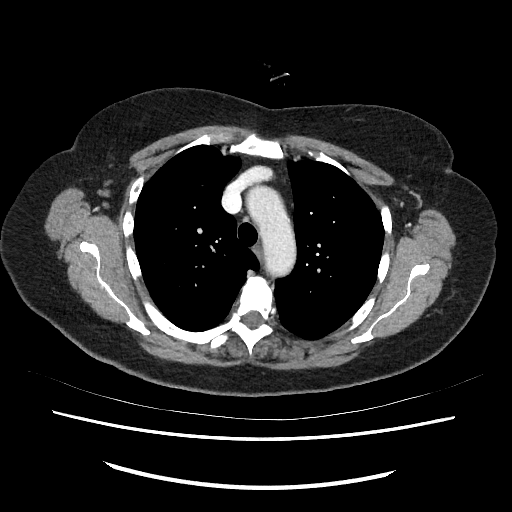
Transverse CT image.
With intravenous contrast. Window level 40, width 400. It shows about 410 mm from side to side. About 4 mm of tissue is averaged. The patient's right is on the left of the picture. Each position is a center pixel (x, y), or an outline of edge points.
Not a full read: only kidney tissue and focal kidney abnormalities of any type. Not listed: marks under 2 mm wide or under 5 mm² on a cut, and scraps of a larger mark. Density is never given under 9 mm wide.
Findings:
The slice lies above the level of the kidneys, by about 18 cm; no kidney tissue is cut.